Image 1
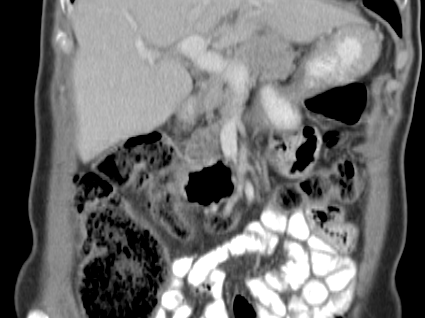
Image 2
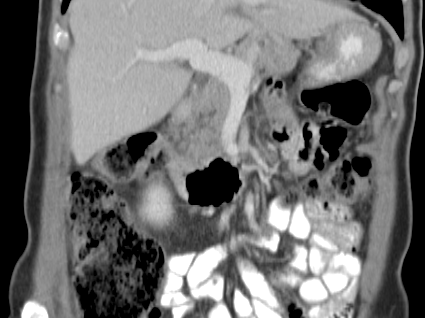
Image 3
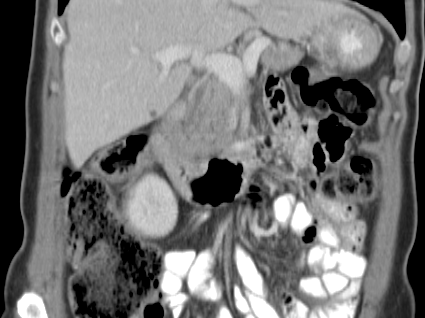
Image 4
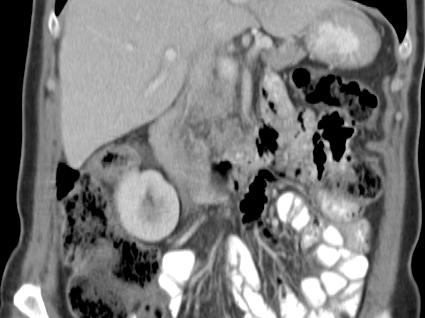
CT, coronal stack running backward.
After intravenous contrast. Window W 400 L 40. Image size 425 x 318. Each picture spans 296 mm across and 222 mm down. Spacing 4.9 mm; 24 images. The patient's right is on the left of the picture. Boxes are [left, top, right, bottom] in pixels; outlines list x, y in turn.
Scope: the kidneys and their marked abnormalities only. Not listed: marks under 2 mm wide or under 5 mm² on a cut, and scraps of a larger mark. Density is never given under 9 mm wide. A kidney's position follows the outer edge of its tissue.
The right kidney comes into view on image 2. Images 1 to 4: no focal abnormality recorded.
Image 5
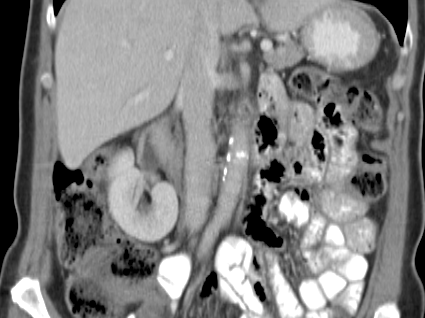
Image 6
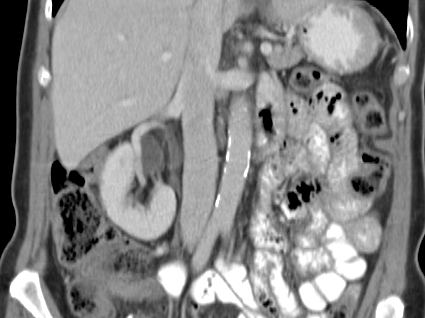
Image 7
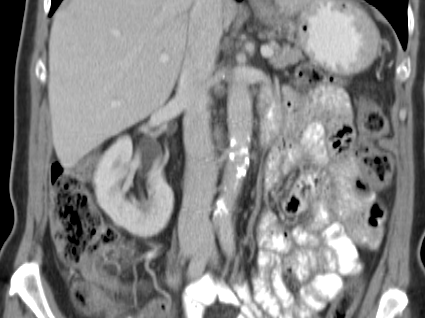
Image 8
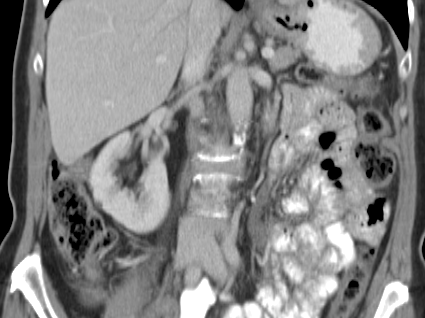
On image 6, right kidney [99, 141, 178, 242]. The right kidney has a focal abnormality of 8 x 4 mm, lateral part, at the junction of the lower pole and mid portion, seen on image 8, [94, 199, 104, 211].
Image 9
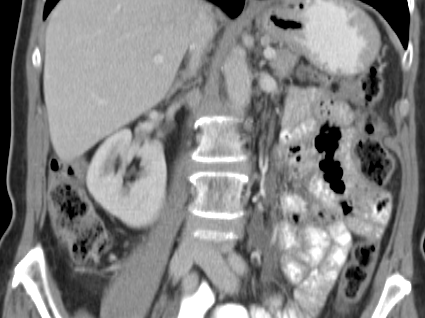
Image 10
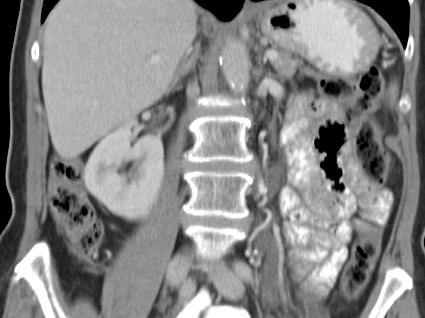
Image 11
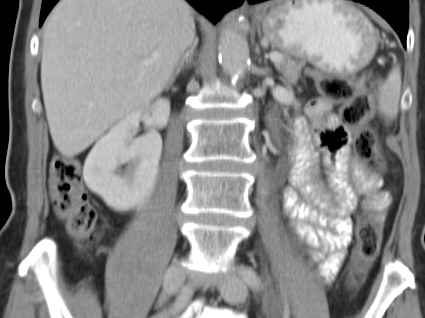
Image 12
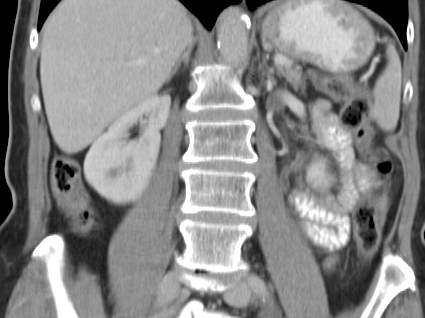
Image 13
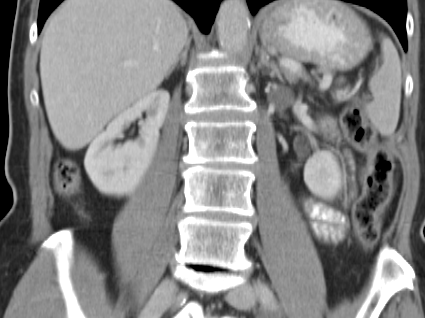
Left kidney: first seen on image 12. Image 12: right kidney [82, 91, 173, 204] and left kidney [305, 155, 336, 192].
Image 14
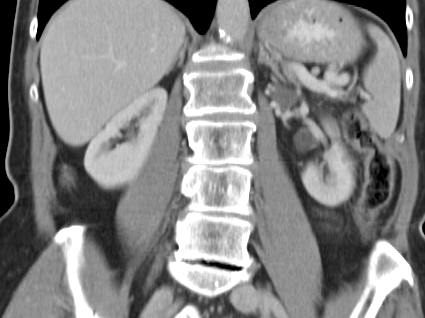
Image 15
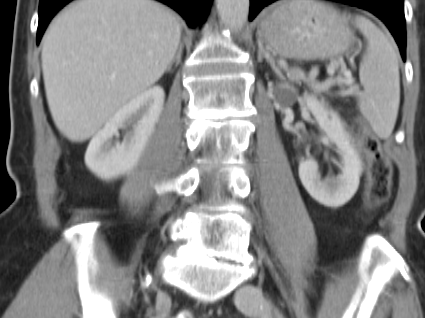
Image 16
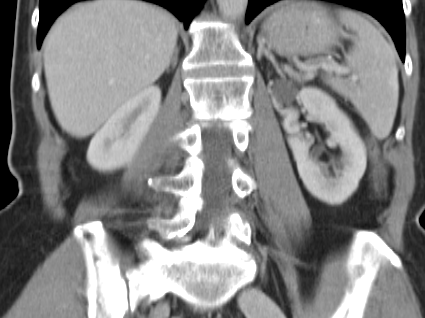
Image 15: right kidney [83, 84, 166, 182] and left kidney [297, 93, 364, 211].
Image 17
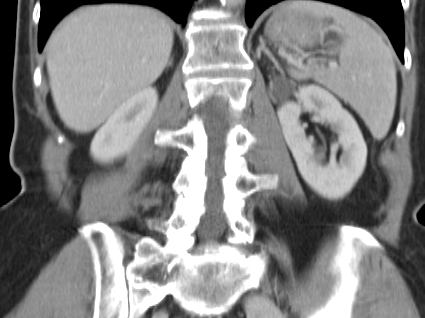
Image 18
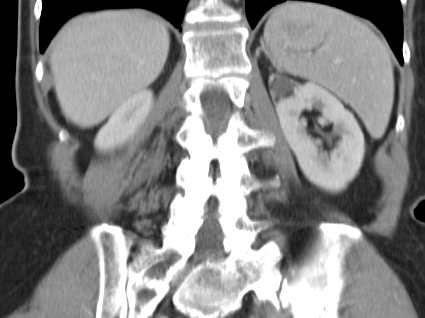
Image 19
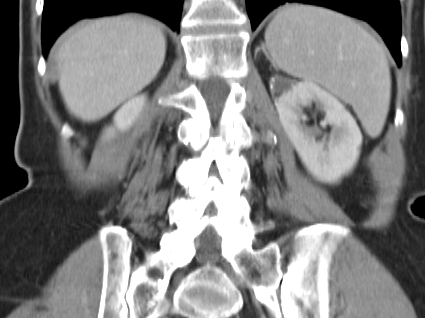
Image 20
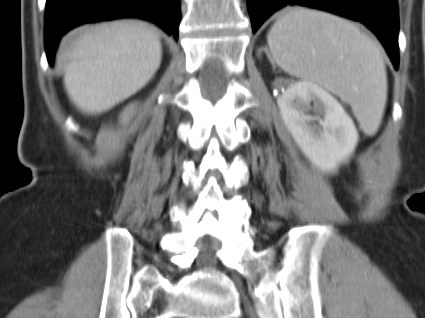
Image 17: right kidney [89, 84, 160, 164] and left kidney [277, 83, 368, 202]. Images 17 to 20: no focal abnormality recorded. The right kidney ends on image 19.
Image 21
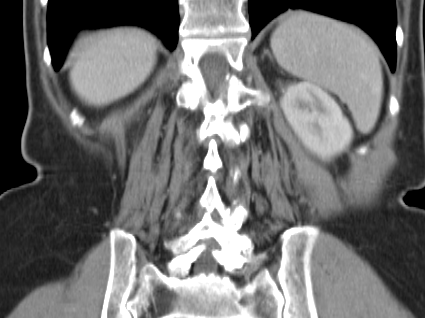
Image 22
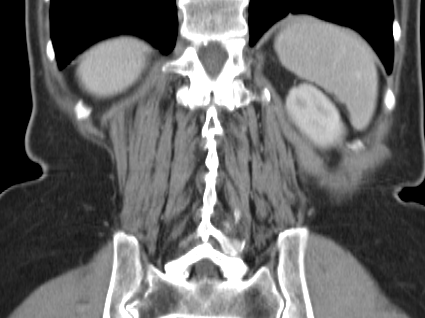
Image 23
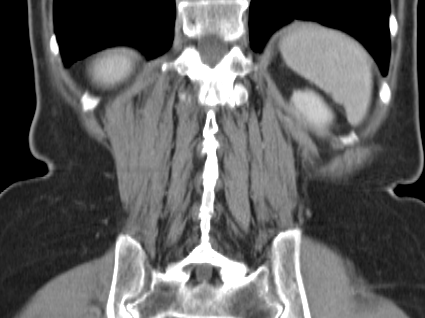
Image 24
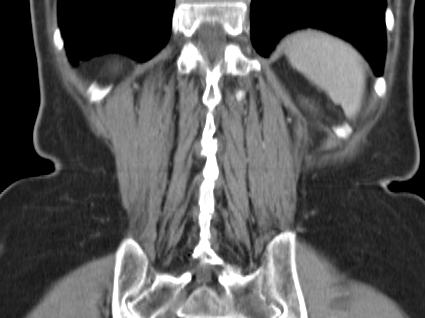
On image 21, left kidney [278, 80, 355, 163]. Images 21 to 24: no focal abnormality recorded. Left kidney: last seen on image 23.
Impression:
Right kidney: about 13 cm long, about 160 mL of kidney tissue, one marked focal abnormality.
Left kidney: about 10 cm long, about 100 mL of kidney tissue.